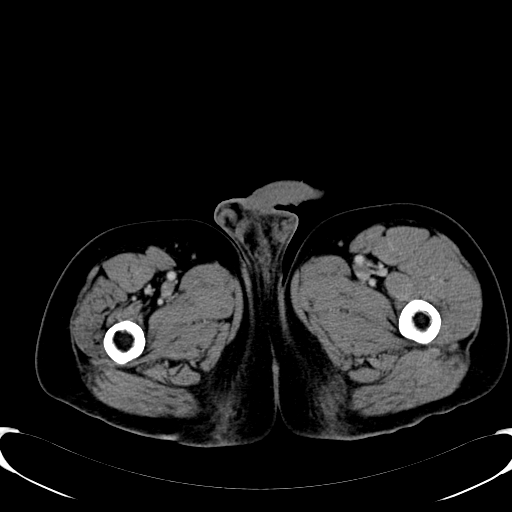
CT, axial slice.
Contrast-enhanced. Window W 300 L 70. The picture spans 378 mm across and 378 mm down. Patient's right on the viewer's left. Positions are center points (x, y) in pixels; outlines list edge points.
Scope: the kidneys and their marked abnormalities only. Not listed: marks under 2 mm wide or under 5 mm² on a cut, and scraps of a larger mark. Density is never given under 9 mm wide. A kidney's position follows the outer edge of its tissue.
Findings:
This slice is about 23 cm below the level of the kidney and shows no kidney.